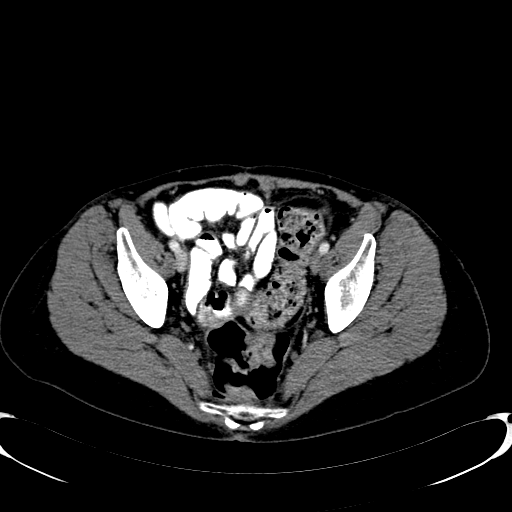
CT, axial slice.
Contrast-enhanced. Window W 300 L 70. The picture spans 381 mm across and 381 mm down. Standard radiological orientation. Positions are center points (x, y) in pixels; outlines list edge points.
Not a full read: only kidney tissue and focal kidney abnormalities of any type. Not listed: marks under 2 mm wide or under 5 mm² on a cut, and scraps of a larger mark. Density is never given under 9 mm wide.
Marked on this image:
The slice lies below the level of the kidneys, by about 14 cm; no kidney tissue is cut.